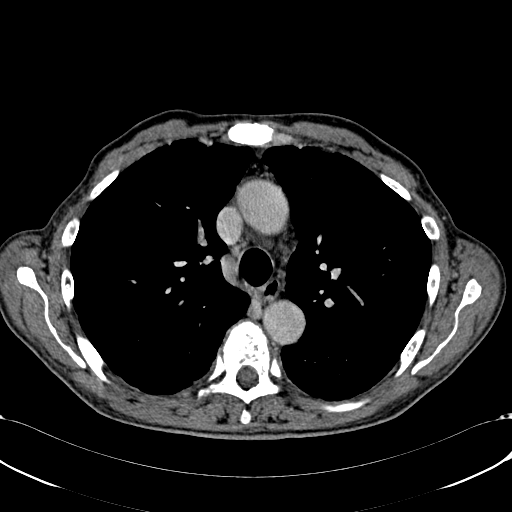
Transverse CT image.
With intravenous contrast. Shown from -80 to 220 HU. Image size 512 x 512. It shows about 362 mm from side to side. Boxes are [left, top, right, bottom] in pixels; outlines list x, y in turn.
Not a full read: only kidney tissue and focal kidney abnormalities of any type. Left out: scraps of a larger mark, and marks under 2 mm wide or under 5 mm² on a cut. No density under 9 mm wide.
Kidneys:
This slice is about 19 cm above the level of the kidneys and shows no kidney.